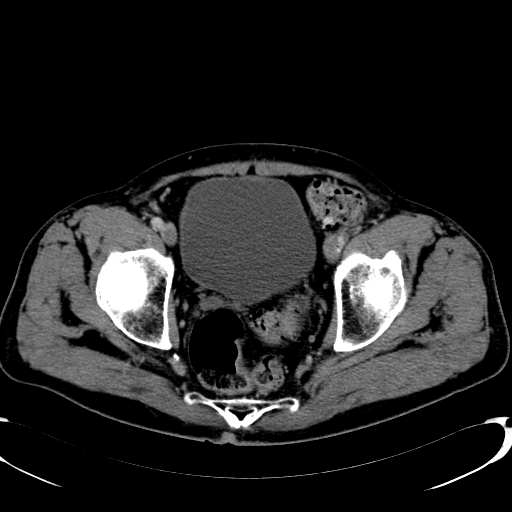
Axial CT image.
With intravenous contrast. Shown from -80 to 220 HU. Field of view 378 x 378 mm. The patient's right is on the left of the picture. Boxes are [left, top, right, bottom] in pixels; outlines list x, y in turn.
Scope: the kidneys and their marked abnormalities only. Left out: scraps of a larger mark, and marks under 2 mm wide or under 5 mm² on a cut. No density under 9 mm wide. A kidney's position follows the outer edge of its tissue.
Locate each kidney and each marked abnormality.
The slice lies below the level of the kidneys, by about 11 cm; no kidney tissue is cut.